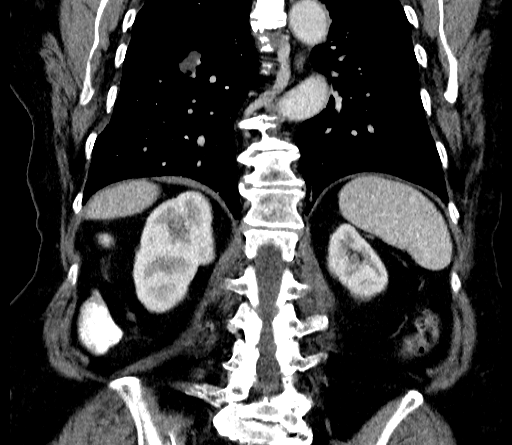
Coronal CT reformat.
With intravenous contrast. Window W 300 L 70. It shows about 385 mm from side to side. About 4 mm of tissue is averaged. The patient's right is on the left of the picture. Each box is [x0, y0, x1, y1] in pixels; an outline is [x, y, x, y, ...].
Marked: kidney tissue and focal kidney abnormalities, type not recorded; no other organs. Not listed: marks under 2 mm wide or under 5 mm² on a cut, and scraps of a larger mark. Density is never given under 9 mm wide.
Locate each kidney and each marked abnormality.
Right kidney [131, 189, 217, 314]. Left kidney tissue: [326, 222, 389, 301].
No abnormality is recorded in either kidney on this cut.